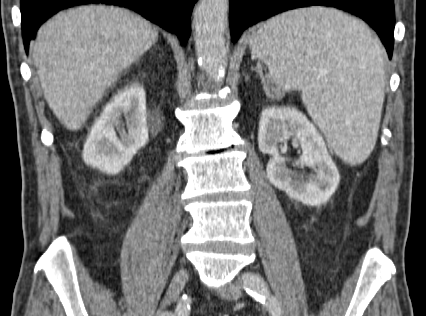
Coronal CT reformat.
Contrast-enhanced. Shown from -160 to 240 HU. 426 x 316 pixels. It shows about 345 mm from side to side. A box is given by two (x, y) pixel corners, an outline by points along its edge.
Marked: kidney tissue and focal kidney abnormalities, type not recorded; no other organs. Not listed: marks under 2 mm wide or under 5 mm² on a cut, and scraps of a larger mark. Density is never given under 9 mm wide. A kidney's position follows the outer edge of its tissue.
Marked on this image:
The right renal parenchyma is at (81, 81)-(148, 176). Left kidney tissue: (256, 105)-(342, 209).
The right kidney has an abnormality of 25 x 14 mm, medial part, at (145, 104)-(165, 137); average density 15 HU, darker than the nearby kidney tissue (about 140 HU). Left renal abnormality, at (320, 185)-(326, 192); under 5 mm on this cut.